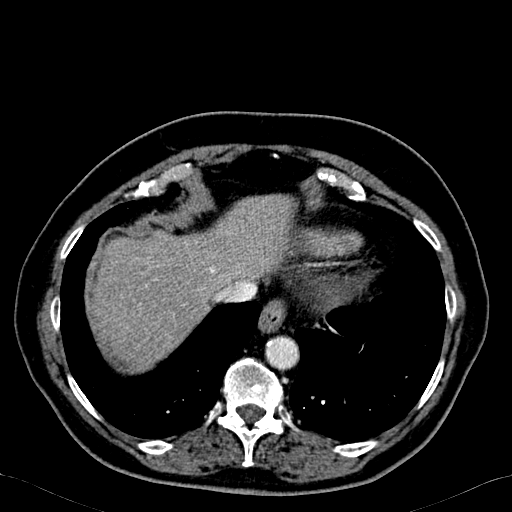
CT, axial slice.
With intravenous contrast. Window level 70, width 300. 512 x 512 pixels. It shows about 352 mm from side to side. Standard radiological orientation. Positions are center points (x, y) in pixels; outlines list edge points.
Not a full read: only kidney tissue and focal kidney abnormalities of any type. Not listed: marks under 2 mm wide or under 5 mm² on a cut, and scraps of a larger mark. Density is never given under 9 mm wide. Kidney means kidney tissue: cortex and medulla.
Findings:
The slice lies above the level of the kidney, by about 6 cm; no kidney tissue is cut.